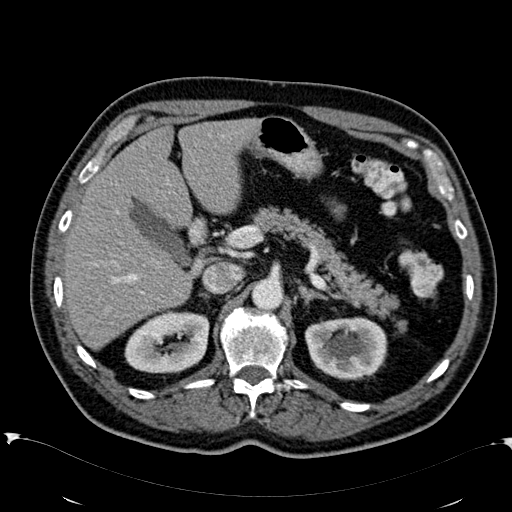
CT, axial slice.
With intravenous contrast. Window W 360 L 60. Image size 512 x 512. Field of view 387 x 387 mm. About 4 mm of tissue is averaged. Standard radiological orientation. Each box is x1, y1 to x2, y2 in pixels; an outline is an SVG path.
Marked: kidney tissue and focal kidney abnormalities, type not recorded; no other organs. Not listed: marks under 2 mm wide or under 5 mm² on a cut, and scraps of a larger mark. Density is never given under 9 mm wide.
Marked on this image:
Right kidney x1=123 y1=310 x2=212 y2=376. Left kidney tissue: x1=303 y1=315 x2=389 y2=381.
No focal abnormality is recorded in either kidney on this cut.